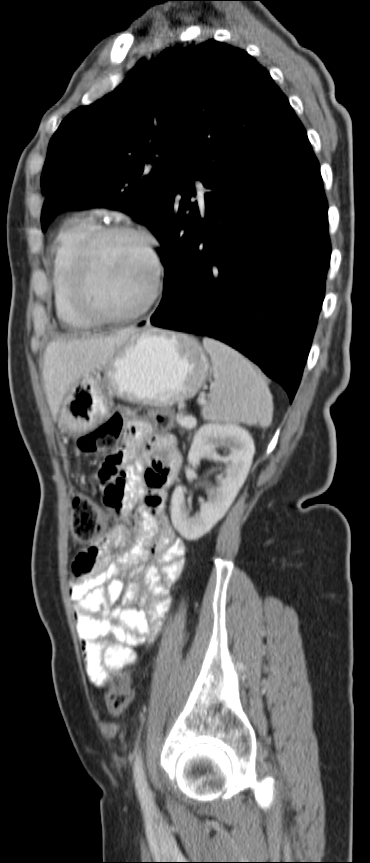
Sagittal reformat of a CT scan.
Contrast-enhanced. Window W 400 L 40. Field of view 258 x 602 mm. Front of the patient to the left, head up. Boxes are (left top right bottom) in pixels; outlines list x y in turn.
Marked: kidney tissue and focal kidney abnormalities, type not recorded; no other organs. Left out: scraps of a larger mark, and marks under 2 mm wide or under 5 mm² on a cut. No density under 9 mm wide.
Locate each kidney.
Left kidney tissue: (168 422 257 543).
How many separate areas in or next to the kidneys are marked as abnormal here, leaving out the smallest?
None to list on this cut.